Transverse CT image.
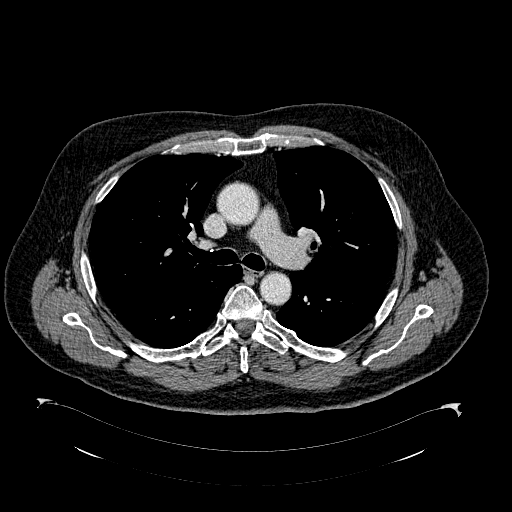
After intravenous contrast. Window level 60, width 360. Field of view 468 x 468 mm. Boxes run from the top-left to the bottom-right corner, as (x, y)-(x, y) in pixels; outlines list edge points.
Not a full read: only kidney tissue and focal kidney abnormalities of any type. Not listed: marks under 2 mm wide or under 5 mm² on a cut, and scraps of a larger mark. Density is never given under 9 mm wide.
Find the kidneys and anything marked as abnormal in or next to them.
This slice is about 16 cm above the level of the kidneys and shows no kidney.